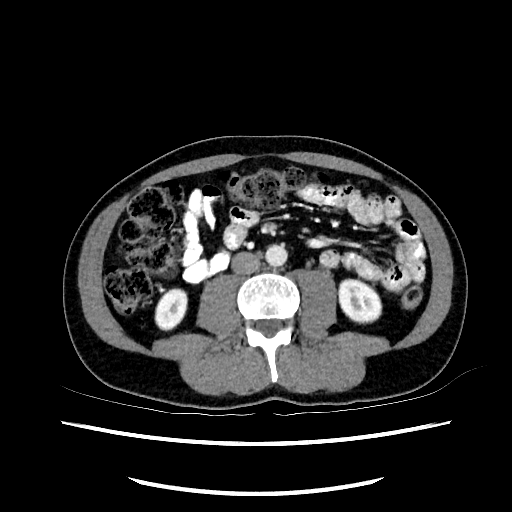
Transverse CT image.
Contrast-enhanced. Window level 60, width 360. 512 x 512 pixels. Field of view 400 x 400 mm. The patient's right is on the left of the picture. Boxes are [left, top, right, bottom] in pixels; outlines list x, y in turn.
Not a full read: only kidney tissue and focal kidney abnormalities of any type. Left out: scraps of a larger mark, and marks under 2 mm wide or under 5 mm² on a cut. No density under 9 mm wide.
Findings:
The right renal parenchyma is at [155, 287, 189, 332]; the slice crosses its lower pole. Left kidney tissue: [337, 278, 383, 325]; the slice crosses its lower pole.
No focal abnormality is marked in either kidney on this image.